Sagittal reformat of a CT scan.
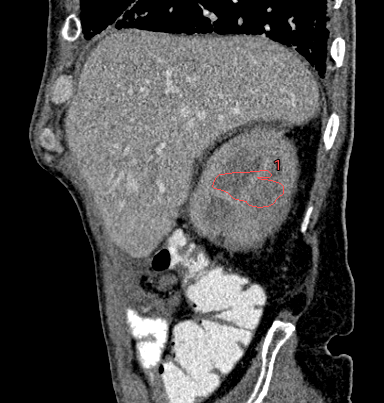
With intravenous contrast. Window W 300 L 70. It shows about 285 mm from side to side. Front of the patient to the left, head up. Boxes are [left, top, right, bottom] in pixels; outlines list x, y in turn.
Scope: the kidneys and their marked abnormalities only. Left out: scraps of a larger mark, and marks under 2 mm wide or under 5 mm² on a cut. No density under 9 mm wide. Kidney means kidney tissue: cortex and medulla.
Right kidney [187, 123, 301, 249].
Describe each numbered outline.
1. Focal lesion of the right kidney, 5.0 x 2.6 cm, mean about 55 HU, close to the kidney tissue beside it (about 65 HU).
Marked but not outlined on the picture:
The right kidney has a focal lesion of 0.6 x 0.4 cm, anterior part, at [219, 236, 226, 245].